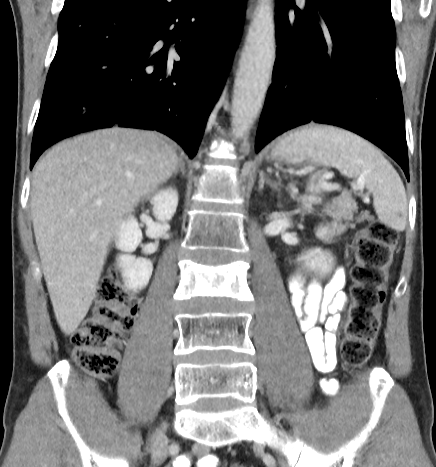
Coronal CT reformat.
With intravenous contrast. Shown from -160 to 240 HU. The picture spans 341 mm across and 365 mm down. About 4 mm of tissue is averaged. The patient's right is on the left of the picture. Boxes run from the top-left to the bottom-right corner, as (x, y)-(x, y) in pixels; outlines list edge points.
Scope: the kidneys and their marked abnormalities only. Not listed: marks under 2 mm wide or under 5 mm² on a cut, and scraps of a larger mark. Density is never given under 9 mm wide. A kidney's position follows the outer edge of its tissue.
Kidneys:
Right kidney tissue: in two parts, outline (131, 218) (136, 220) (141, 232) (142, 241) (130, 253) (137, 258) (147, 259) (152, 263) (151, 275) (148, 283) (146, 285) (137, 287) (129, 287) (127, 285) (126, 278) (122, 275) (122, 268) (119, 265) (119, 256) (124, 253) (118, 248) (120, 228) (126, 224) and outline (168, 189) (173, 189) (173, 191) (177, 198) (178, 205) (171, 218) (165, 220) (164, 219) (159, 220) (156, 217) (155, 212) (150, 205) (150, 199) (159, 193) (167, 192). Left kidney tissue: in two parts, outline (311, 249) (321, 250) (330, 257) (332, 260) (332, 269) (330, 274) (328, 275) (316, 275) (306, 267) (305, 253) (308, 250) and (314, 225)-(331, 242).
No focal lesion is recorded in either kidney on this cut.